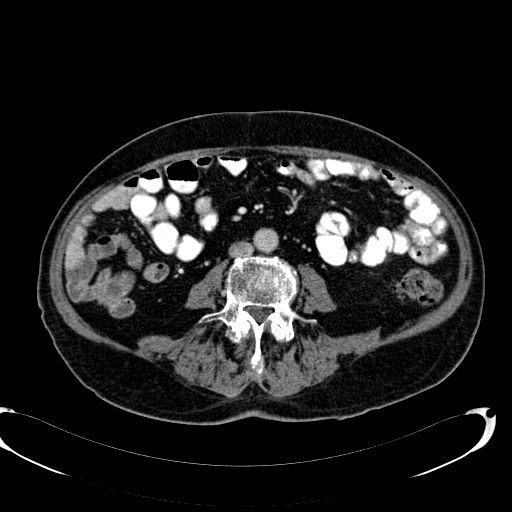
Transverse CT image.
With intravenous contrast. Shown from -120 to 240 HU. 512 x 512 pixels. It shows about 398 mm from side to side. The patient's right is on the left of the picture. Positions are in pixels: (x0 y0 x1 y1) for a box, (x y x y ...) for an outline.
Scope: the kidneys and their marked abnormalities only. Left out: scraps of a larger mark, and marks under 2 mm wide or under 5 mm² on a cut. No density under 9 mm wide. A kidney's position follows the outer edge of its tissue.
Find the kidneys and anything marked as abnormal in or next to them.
No kidney is on this slice, which lies less than 3 cm below the level of the kidneys.